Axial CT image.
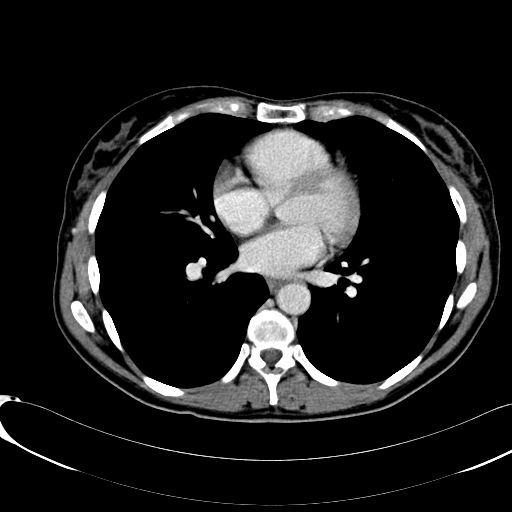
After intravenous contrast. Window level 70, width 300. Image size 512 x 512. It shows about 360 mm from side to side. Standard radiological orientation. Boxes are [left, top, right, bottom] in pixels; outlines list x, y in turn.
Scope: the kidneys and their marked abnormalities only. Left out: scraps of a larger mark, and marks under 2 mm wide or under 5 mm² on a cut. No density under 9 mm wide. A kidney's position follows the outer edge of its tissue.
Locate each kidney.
This slice is about 9 cm above the level of the kidneys and shows no kidney.
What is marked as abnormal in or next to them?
None.